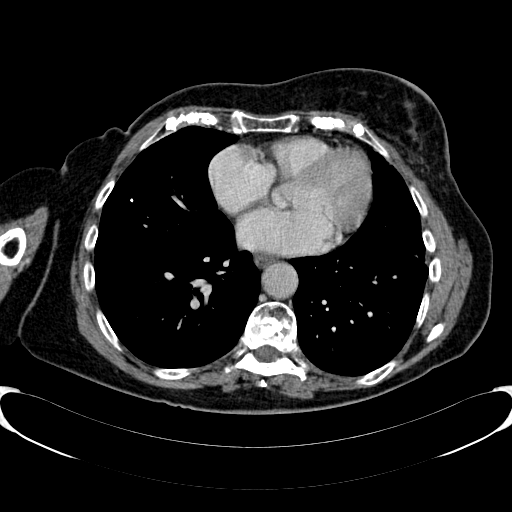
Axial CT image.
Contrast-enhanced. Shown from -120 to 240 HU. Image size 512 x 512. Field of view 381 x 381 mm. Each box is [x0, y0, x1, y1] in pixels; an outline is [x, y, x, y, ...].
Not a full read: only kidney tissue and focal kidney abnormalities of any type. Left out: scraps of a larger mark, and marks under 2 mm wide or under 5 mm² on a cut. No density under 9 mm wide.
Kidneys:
No kidney is on this slice, which lies about 6 cm above the level of the kidneys.